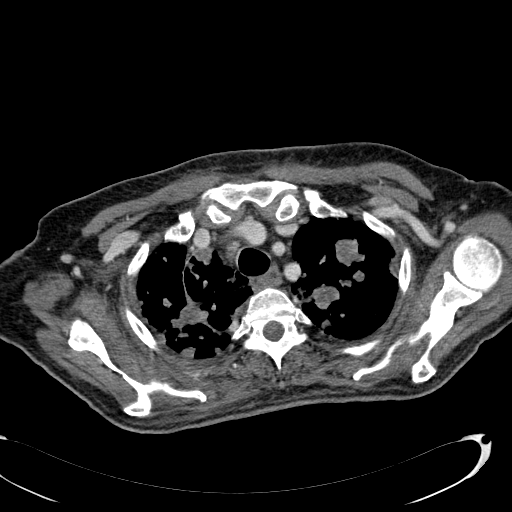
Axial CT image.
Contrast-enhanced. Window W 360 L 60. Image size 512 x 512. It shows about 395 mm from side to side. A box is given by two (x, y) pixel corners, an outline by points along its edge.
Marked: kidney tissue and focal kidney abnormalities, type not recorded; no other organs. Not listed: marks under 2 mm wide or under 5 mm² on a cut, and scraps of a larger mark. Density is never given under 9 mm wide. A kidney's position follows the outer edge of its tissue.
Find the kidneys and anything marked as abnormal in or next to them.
This slice is about 22 cm above the level of the kidneys and shows no kidney.